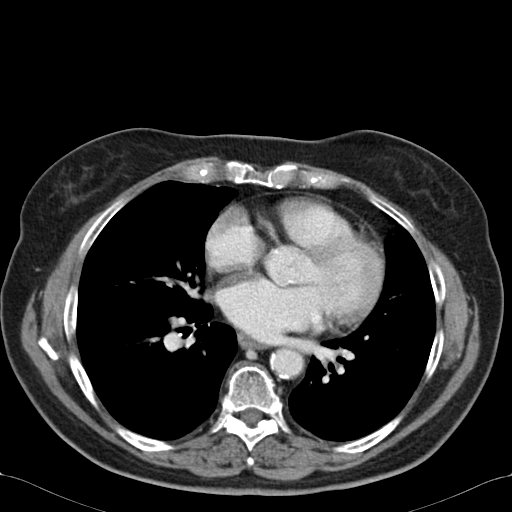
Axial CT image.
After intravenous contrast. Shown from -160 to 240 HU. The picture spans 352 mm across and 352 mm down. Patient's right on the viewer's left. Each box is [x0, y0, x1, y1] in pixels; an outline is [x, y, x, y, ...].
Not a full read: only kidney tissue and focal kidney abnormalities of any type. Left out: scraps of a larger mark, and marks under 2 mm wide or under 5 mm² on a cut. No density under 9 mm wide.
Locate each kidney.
The slice lies above the level of the kidney, by roughly 12 cm; no kidney tissue is cut.
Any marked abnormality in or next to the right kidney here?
No.
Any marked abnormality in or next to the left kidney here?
No.